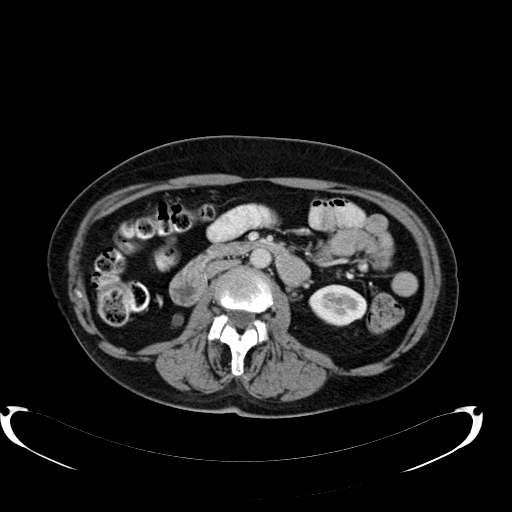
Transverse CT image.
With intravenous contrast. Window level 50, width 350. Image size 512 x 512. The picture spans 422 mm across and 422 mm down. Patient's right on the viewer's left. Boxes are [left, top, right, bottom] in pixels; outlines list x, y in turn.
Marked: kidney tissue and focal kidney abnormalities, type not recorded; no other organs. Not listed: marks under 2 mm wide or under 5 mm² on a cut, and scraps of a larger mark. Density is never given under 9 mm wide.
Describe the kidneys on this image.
The right kidney ends at about this level. Left kidney [307, 283, 368, 328]; the slice crosses its lower pole.
No focal abnormality is marked in the left kidney on this image.